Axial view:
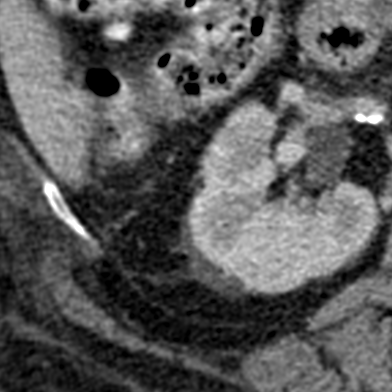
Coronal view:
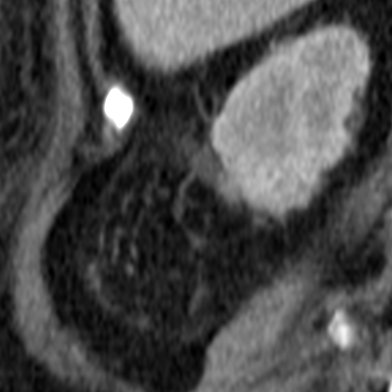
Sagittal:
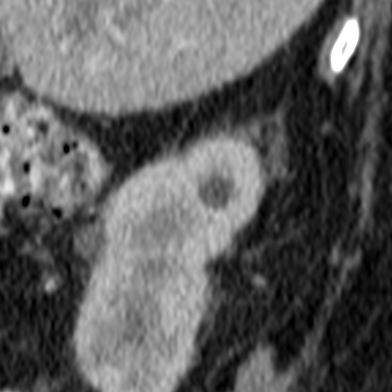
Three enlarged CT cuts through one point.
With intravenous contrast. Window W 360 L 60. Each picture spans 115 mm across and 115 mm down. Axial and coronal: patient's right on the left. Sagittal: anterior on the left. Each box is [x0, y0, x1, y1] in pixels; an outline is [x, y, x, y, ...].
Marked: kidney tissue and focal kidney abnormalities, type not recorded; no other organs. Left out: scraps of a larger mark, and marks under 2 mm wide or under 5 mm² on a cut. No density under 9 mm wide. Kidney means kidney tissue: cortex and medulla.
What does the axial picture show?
Right kidney tissue: outline [245, 101, 255, 101, 272, 120, 270, 157, 275, 164, 275, 171, 272, 174, 269, 188, 264, 195, 268, 201, 280, 202, 282, 204, 315, 204, 325, 199, 342, 185, 351, 183, 367, 191, 381, 205, 382, 209, 379, 222, 374, 227, 365, 245, 338, 272, 299, 286, 277, 289, 272, 294, 265, 289, 248, 289, 243, 284, 242, 277, 235, 270, 221, 267, 205, 259, 196, 247, 196, 234, 190, 221, 193, 200, 201, 184, 201, 165, 209, 151, 212, 137, 226, 120, 242, 107].
Focal abnormality of the right kidney, posterolateral part, 27 by 13 mm, outline [186, 218, 190, 219, 193, 224, 193, 230, 196, 233, 196, 249, 206, 259, 222, 267, 236, 270, 242, 276, 242, 288, 236, 297, 229, 297, 207, 286, 202, 281, 196, 278, 191, 278, 190, 263, 182, 250, 182, 225]; about 10 HU inside, lower than the kidney tissue beside it (about 120 HU).
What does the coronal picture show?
Right kidney tissue: outline [336, 21, 351, 25, 360, 37, 366, 41, 370, 58, 368, 79, 363, 87, 356, 88, 351, 94, 354, 99, 353, 109, 343, 120, 344, 126, 350, 135, 351, 145, 343, 160, 318, 187, 310, 201, 302, 204, 290, 204, 283, 208, 263, 208, 248, 201, 240, 194, 232, 192, 229, 186, 230, 181, 225, 175, 233, 165, 227, 159, 220, 157, 213, 145, 215, 118, 228, 100, 229, 93, 244, 79, 245, 73, 253, 69, 275, 46, 289, 46, 299, 39, 305, 31, 319, 24, 328, 24].
- Focal abnormality of the right kidney, lateral part, 15 by 11 mm, at [184, 149, 237, 185].
- Focal abnormality of the right kidney, at [274, 33, 300, 49]; only its edge is cut here.
- 14 by 7 mm focal abnormality of the right kidney, medial part, at [341, 86, 369, 139].
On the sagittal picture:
Right kidney tissue: outline [224, 131, 247, 132, 253, 138, 258, 153, 259, 167, 256, 170, 260, 174, 260, 195, 258, 202, 242, 221, 226, 257, 218, 269, 212, 295, 207, 302, 198, 332, 193, 339, 189, 367, 173, 391, 99, 391, 79, 373, 74, 349, 74, 332, 85, 290, 91, 280, 97, 261, 107, 246, 105, 220, 110, 201, 120, 185, 142, 169, 149, 167, 166, 156, 185, 151, 201, 139].
The right kidney has a focal abnormality of 14 by 10 mm, anterior part, at [71, 217, 110, 266].
Right renal focal abnormality, at [84, 354, 104, 363]; only its edge is cut here.
The right kidney has a focal abnormality of 12 by 11 mm, posterior part, at [194, 171, 238, 211].
The right kidney has a focal abnormality of 12 by 11 mm, posterior part, at [254, 145, 291, 185].
The focal abnormality at [180, 216, 244, 299] (axial), [184, 149, 237, 185] (coronal) and [254, 145, 291, 185] (sagittal) is one and the same: right kidney, posterolateral part, at the junction of the mid portion and upper pole, 18 mm wide, 23 mm deep and 11 mm tall on these cuts.